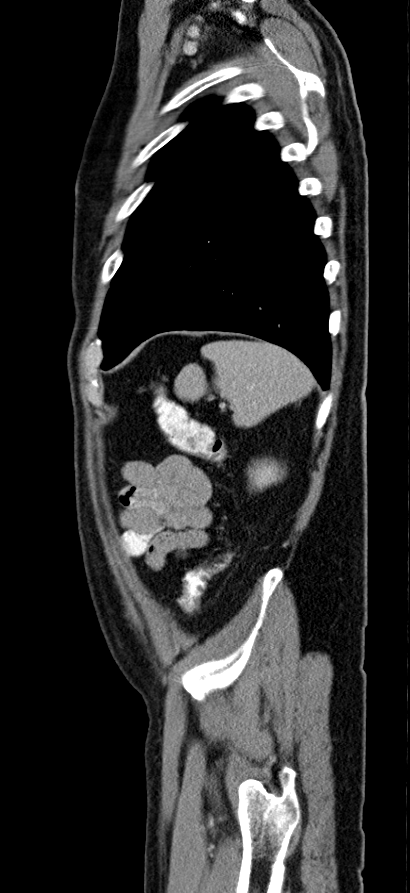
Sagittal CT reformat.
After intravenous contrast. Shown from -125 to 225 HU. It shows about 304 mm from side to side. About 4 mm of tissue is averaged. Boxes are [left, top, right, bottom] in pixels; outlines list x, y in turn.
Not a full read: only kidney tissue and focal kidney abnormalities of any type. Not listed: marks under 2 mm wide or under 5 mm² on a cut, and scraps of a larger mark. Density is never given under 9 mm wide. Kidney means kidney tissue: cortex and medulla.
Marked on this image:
Left kidney tissue: outline [262, 461, 273, 461, 275, 462, 281, 469, 281, 477, 277, 482, 272, 485, 270, 485, 266, 488, 259, 489, 256, 488, 253, 485, 249, 476, 250, 471, 254, 465].
The left kidney shows no marked abnormality here.